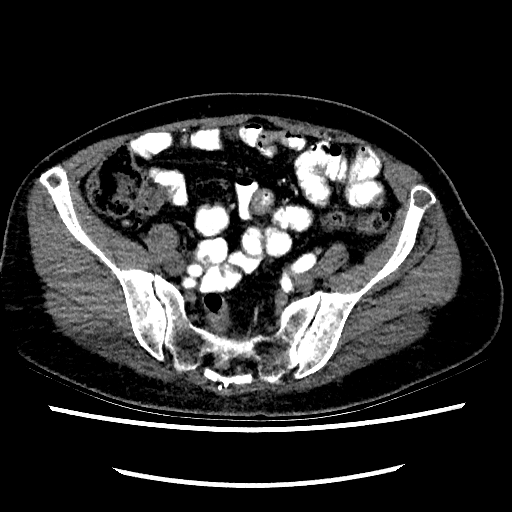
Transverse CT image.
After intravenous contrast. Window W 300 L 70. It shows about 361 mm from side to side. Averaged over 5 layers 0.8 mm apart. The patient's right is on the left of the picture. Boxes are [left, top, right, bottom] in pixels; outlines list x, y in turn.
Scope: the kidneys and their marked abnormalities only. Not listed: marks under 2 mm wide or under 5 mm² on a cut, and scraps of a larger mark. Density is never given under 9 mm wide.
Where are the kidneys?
This slice is about 5 cm below the level of the kidneys and shows no kidney.
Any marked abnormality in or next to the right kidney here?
No.
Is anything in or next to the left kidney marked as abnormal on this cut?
No.